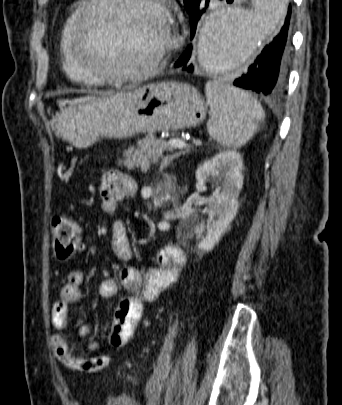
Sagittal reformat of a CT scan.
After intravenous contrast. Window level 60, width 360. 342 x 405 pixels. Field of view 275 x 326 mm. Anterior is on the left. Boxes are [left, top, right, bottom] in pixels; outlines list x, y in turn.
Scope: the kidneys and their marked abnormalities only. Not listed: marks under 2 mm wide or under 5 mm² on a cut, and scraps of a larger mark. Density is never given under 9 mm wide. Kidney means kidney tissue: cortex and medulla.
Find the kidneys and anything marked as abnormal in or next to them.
Left kidney [194, 147, 246, 254].
6 x 2 mm lesion of the left kidney, at [194, 238, 204, 243]. Lesion of the left kidney, at [213, 215, 219, 222]; smaller than 5 mm in this plane.